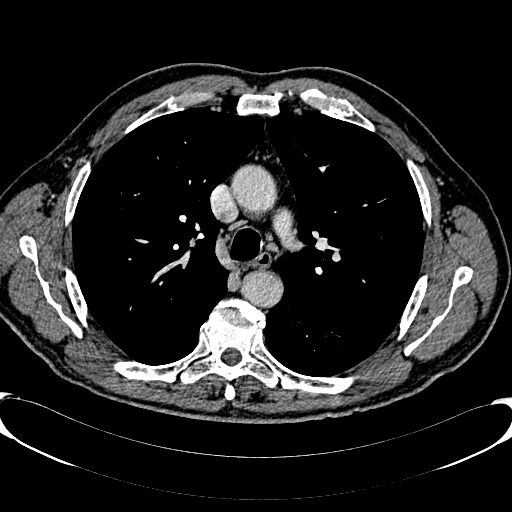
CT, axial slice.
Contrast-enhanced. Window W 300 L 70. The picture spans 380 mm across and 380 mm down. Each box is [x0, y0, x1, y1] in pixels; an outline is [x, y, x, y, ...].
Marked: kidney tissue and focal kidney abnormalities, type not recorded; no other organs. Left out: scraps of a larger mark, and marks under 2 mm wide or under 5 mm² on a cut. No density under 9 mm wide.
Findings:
No kidney is on this slice, which lies about 18 cm above the level of the kidneys.